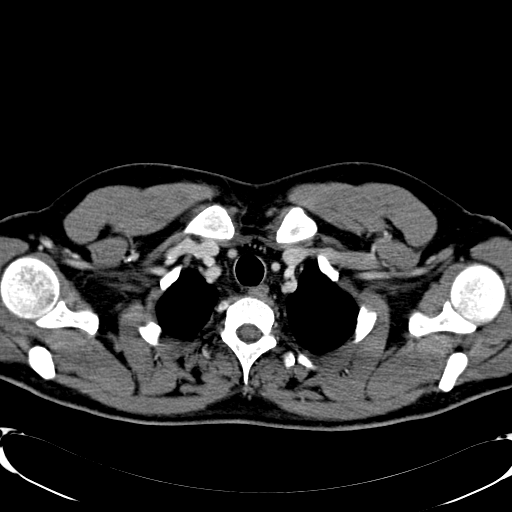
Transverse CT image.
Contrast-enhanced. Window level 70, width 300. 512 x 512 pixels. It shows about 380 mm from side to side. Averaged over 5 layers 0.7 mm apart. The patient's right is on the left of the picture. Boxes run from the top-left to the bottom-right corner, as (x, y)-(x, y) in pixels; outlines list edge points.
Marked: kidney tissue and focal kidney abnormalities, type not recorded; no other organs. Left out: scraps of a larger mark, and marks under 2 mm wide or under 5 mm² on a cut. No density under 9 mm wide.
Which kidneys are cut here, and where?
The slice lies above the level of the kidneys, by roughly 23 cm; no kidney tissue is cut.
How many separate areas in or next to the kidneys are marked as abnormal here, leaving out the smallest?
None.